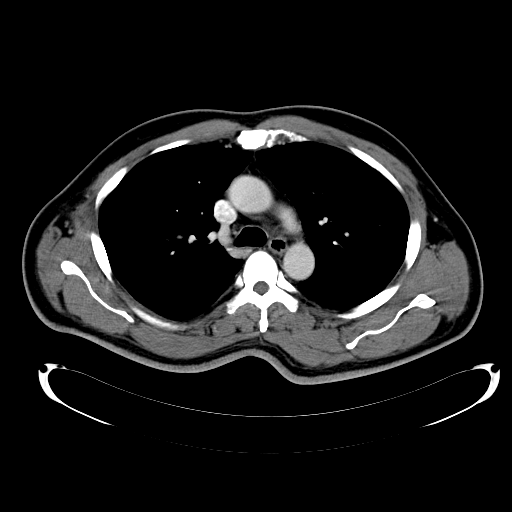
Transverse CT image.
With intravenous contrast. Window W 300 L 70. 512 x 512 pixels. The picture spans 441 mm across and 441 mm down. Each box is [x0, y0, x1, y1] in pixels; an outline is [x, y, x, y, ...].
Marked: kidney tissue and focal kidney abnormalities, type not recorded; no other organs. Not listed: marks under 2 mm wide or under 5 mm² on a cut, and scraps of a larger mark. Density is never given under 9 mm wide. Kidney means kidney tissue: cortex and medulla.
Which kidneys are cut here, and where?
The slice lies above the level of the kidneys, by about 16 cm; no kidney tissue is cut.
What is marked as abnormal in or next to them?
None.